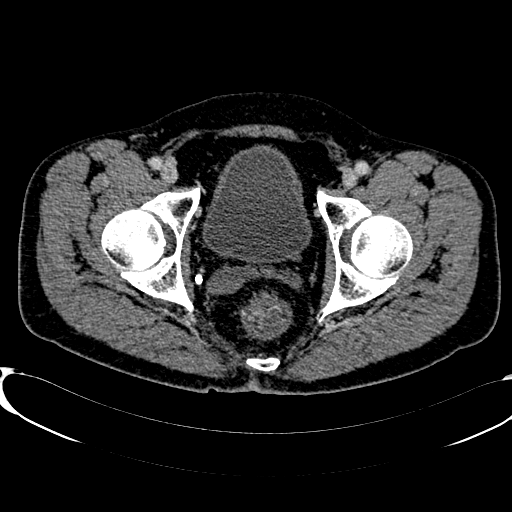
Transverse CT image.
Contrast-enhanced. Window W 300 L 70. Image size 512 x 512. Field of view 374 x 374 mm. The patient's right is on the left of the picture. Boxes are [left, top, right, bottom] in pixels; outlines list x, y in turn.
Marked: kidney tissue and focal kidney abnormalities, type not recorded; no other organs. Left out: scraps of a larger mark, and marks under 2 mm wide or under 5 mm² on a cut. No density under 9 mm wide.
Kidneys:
The slice lies below the level of the kidneys, by about 18 cm; no kidney tissue is cut.